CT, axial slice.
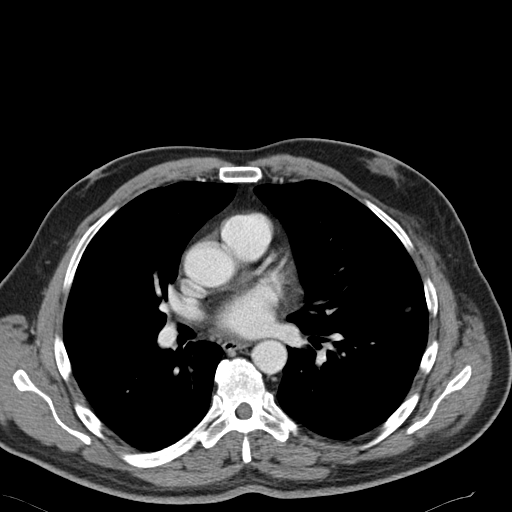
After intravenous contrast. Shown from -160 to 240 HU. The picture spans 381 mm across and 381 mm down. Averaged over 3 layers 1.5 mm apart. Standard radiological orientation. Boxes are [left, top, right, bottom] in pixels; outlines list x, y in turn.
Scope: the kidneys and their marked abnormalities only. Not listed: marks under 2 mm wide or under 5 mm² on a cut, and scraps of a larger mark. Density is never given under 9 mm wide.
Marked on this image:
No kidney is on this slice, which lies roughly 13 cm above the level of the kidneys.